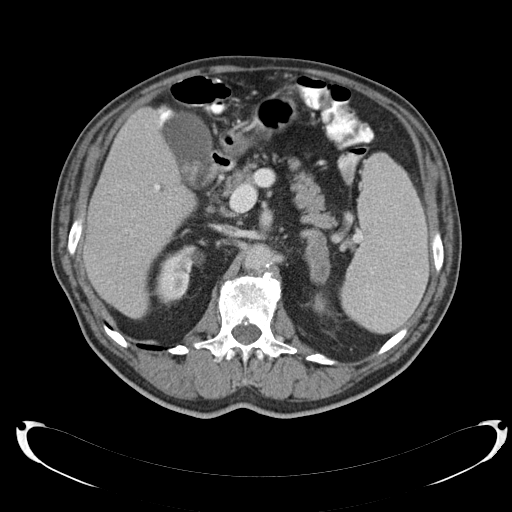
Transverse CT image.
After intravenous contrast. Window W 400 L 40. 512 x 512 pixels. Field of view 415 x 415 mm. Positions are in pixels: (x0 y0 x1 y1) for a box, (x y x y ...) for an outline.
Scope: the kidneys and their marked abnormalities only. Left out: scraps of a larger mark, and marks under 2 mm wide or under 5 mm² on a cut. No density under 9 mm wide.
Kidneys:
Right kidney tissue: (153 244 200 305), cut through its upper pole. Left kidney tissue: (311 293 328 315); the slice crosses its upper pole.
| Finding | Site and notes | Size | Density | Location |
|---|---|---|---|---|
| focal lesion, right kidney | anteromedial part | 12 x 11 mm | mean about 10 HU, close to water in density | (190 250 206 265) |
No focal lesion is recorded in the left kidney on this cut.